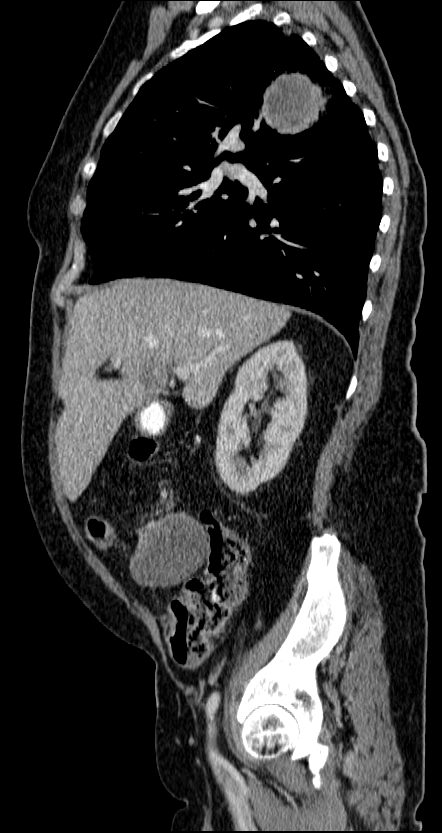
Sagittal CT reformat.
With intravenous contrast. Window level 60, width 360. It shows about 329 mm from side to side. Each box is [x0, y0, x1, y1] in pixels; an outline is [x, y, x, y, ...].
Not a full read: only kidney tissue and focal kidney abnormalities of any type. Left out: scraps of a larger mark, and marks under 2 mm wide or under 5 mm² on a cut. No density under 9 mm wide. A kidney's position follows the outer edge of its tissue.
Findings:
Right kidney tissue: [214, 339, 309, 496].
No focal abnormality is marked in the right kidney on this image.